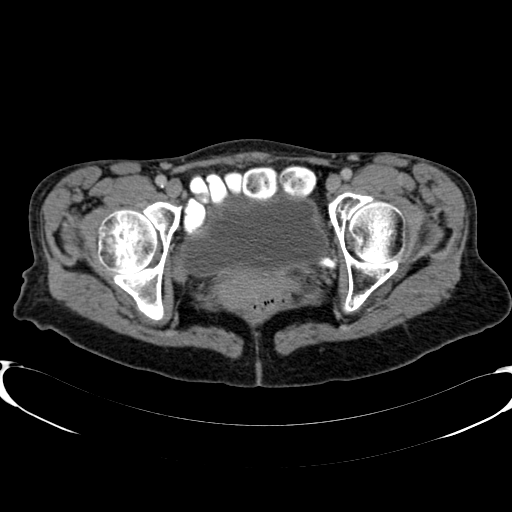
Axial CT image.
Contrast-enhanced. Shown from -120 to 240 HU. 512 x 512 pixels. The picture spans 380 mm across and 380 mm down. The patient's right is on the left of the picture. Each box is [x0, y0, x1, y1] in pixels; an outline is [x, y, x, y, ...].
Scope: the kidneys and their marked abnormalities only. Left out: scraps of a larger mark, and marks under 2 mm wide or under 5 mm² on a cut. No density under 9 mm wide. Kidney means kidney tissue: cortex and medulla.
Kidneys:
The slice lies below the level of the kidneys, by about 15 cm; no kidney tissue is cut.